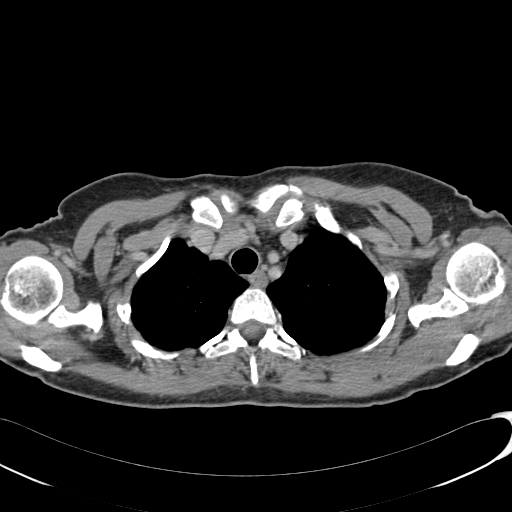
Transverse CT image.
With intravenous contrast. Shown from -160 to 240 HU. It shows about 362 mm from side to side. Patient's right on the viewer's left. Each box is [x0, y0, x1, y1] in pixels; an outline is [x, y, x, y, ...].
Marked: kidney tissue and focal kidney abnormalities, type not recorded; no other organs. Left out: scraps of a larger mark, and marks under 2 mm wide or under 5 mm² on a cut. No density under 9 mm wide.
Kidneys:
The slice lies above the level of the kidneys, by roughly 19 cm; no kidney tissue is cut.